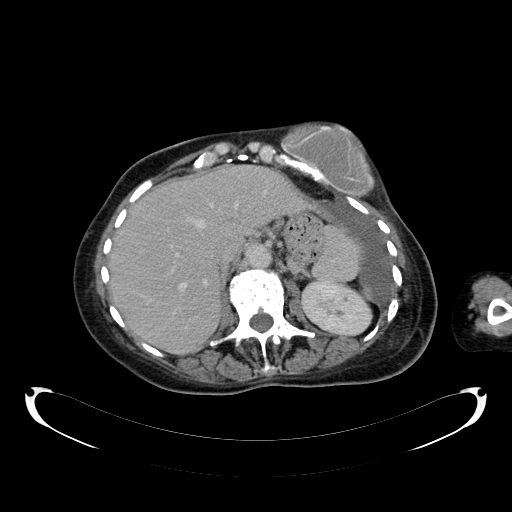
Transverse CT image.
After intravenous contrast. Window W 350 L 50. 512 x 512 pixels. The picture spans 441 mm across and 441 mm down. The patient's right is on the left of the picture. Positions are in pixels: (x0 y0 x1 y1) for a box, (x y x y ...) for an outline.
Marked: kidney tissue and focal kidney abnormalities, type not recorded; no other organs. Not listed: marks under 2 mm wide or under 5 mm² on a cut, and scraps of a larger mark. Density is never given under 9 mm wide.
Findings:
No right kidney on this image. Left kidney (299 278 374 338); the slice crosses its upper pole.
- Focal abnormality of the left kidney, at (343 296 348 302); seen only at its margin on this cut.